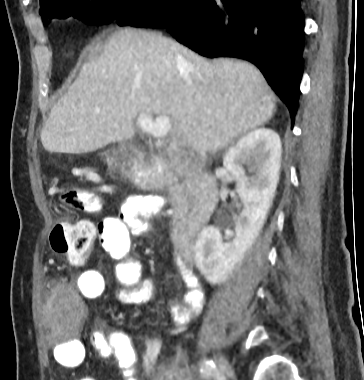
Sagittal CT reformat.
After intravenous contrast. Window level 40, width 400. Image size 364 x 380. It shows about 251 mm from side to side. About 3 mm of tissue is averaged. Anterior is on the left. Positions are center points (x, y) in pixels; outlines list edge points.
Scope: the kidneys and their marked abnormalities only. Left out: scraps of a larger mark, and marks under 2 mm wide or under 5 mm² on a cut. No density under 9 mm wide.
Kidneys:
Right kidney tissue: outline (259, 128) (268, 128) (274, 131) (279, 138) (282, 149) (280, 169) (275, 184) (272, 202) (264, 219) (264, 222) (257, 233) (254, 244) (245, 254) (239, 258) (227, 278) (217, 284) (213, 284) (208, 281) (196, 263) (196, 244) (203, 230) (206, 227) (213, 227) (217, 229) (220, 239) (223, 243) (231, 240) (236, 234) (236, 221) (244, 205) (244, 203) (238, 195) (238, 185) (236, 180) (231, 172) (224, 165) (224, 161) (227, 150) (230, 147) (239, 139).
No focal abnormality is recorded in the right kidney on this cut.